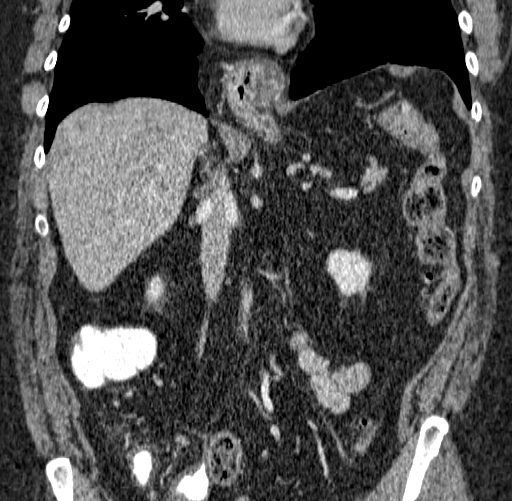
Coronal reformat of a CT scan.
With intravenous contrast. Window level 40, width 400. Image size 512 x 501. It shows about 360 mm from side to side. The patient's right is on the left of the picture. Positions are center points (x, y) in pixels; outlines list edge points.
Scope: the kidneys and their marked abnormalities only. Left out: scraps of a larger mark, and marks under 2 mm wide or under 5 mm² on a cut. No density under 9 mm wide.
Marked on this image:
Right kidney tissue: outline (156, 278) (160, 279) (162, 282) (162, 292) (158, 299) (151, 299) (149, 294) (149, 289) (152, 285) (152, 282). Left kidney tissue: outline (334, 252) (356, 252) (367, 261) (370, 267) (370, 272) (368, 275) (367, 284) (364, 287) (363, 292) (360, 294) (357, 294) (352, 297) (342, 296) (336, 281) (329, 271) (329, 258) (331, 254).
No focal lesion is recorded in either kidney on this cut.